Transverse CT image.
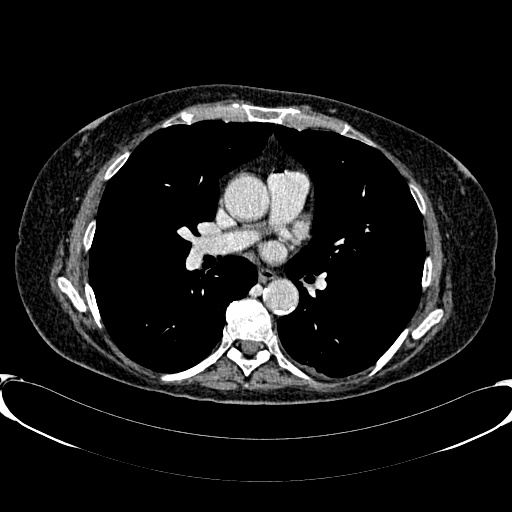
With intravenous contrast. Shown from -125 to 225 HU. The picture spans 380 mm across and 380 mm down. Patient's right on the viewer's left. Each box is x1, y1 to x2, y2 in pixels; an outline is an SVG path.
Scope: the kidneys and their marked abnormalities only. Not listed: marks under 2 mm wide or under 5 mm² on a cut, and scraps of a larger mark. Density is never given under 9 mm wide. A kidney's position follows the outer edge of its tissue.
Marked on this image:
No kidney is on this slice, which lies roughly 17 cm above the level of the kidney.